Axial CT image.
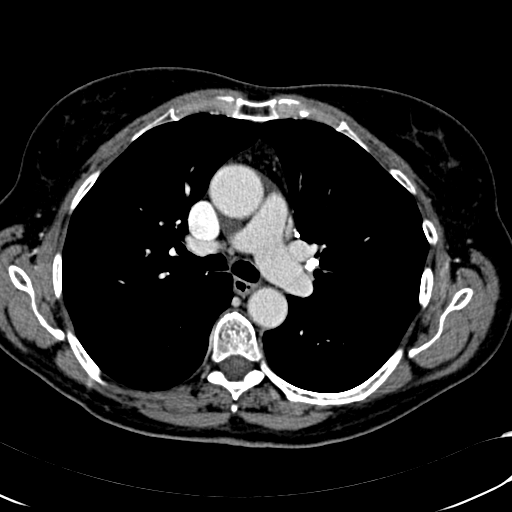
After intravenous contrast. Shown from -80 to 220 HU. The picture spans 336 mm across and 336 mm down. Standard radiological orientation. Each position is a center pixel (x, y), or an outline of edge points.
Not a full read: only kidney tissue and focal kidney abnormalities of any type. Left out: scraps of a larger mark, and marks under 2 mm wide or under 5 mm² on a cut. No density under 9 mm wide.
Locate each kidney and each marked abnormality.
No kidney is on this slice, which lies roughly 16 cm above the level of the kidneys.